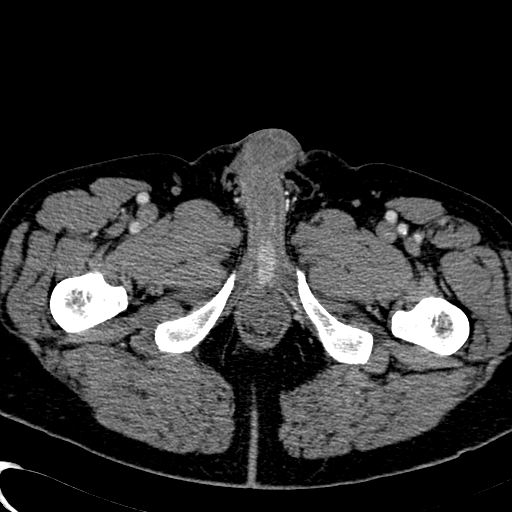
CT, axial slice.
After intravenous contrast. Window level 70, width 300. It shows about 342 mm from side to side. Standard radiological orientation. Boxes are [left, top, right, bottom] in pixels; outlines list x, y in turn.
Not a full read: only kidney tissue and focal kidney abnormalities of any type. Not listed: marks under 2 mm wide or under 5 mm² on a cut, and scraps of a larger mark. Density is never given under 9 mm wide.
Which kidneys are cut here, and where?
No kidney is on this slice, which lies about 21 cm below the level of the kidneys.
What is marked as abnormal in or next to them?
None.